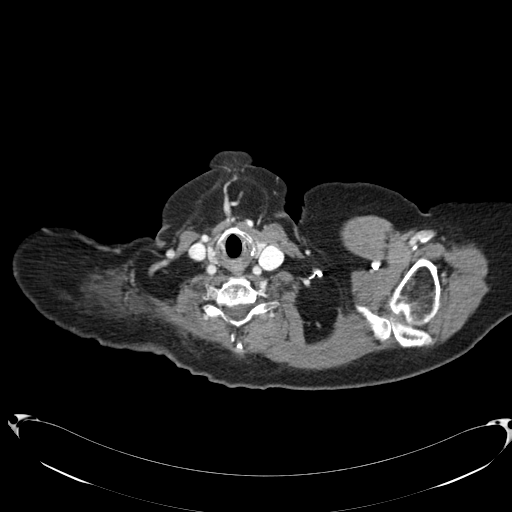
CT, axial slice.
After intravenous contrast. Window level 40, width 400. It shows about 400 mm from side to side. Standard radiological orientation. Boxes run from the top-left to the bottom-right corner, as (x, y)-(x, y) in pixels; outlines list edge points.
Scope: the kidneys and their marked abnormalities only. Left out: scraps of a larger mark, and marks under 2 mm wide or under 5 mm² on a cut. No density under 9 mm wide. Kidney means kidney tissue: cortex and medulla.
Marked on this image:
This slice is roughly 27 cm above the level of the kidneys and shows no kidney.